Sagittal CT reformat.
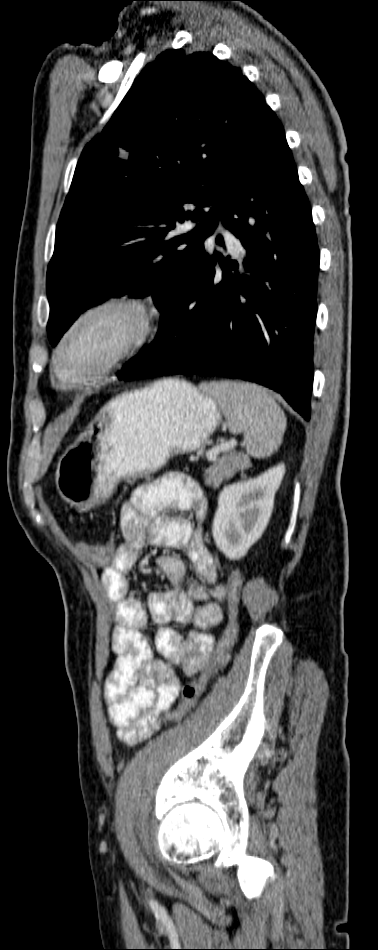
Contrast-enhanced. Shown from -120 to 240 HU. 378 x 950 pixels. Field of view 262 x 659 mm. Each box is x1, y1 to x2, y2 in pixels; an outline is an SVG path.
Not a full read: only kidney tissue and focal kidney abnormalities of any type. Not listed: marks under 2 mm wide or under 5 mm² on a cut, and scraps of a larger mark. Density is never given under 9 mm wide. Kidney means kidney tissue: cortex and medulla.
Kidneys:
Left kidney x1=210 y1=463 x2=286 y2=560.
The left kidney shows no marked abnormality here.